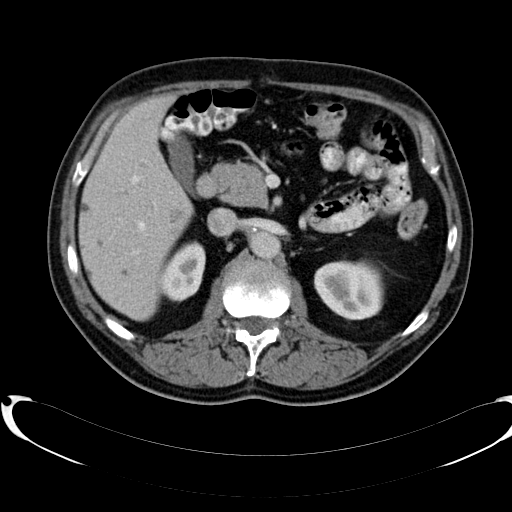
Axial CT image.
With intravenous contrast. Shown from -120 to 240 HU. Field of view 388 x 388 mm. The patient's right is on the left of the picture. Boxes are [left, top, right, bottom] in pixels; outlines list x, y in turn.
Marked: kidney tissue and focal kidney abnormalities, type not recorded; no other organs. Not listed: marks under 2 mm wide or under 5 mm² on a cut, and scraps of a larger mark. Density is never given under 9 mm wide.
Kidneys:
The right renal parenchyma is at [160, 242, 208, 302], cut through its upper pole. The left renal parenchyma is at [312, 261, 383, 322], at the level of its upper pole.
No focal abnormality is marked in either kidney on this image.